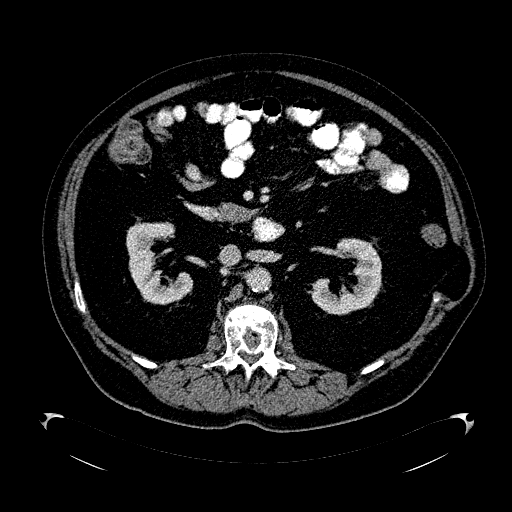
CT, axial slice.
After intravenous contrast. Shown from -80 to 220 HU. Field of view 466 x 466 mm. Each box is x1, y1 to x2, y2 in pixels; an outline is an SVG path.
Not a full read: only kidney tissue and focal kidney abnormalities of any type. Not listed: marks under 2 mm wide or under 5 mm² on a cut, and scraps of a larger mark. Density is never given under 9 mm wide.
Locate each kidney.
Right kidney x1=124 y1=221 x2=195 y2=307. Left kidney x1=310 y1=236 x2=383 y2=315.
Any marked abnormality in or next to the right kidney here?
None to list on this cut.
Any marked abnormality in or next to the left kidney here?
None to list on this cut.